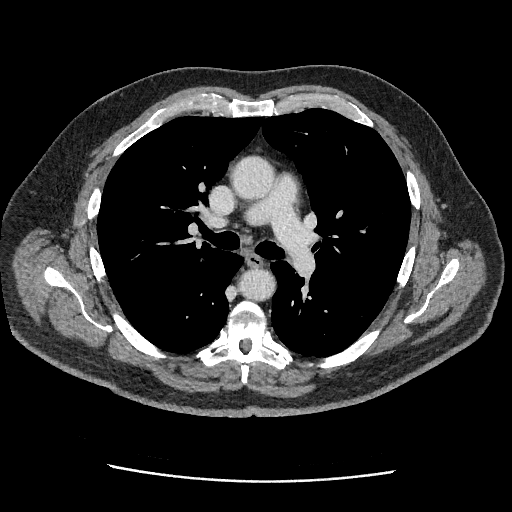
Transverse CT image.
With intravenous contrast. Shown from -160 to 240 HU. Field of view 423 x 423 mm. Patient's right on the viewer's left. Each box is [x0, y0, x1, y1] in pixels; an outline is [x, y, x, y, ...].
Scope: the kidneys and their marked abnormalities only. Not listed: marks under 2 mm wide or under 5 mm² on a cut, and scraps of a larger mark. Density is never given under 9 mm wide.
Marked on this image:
The slice lies above the level of the kidneys, by roughly 16 cm; no kidney tissue is cut.